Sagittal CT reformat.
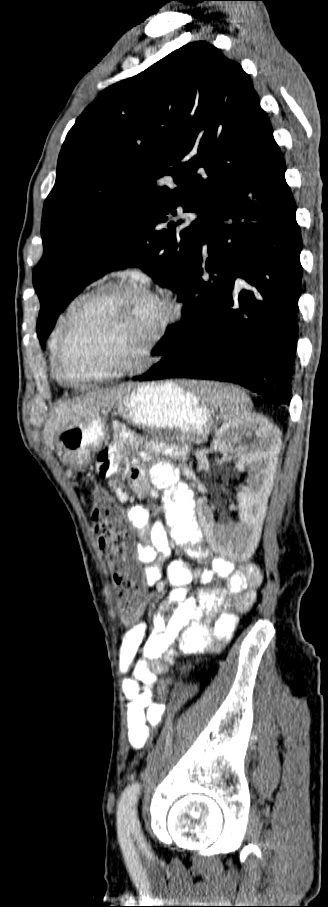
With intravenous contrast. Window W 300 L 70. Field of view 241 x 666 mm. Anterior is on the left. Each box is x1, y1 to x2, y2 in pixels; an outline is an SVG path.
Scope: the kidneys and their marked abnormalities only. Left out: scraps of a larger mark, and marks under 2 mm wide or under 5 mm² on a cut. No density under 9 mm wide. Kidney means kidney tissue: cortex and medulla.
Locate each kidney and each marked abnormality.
Left kidney x1=195 y1=411 x2=284 y2=564.
No lesion is recorded in the left kidney on this cut.